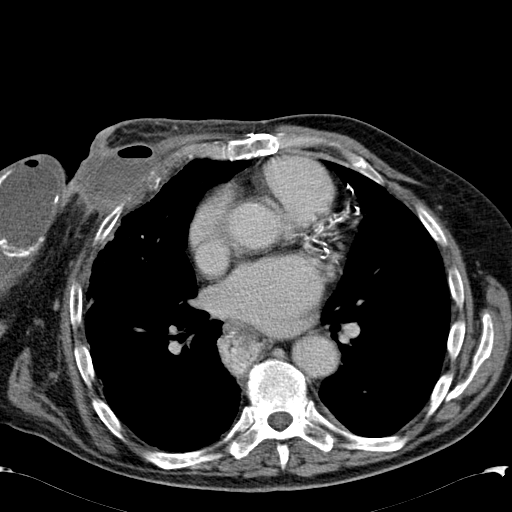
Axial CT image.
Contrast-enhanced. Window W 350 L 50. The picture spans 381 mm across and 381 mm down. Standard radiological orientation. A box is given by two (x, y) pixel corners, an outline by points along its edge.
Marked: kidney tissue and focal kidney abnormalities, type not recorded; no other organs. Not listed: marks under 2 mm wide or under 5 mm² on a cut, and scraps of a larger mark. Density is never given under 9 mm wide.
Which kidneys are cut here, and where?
No kidney is on this slice, which lies roughly 12 cm above the level of the kidneys.
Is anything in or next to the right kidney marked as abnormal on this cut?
No.
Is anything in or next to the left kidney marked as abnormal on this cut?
No.